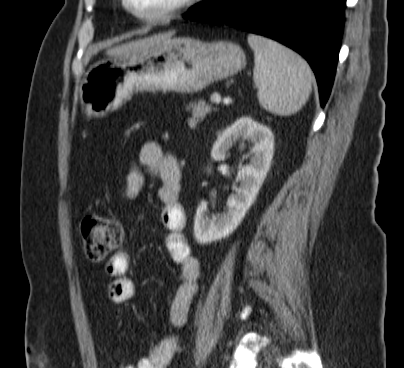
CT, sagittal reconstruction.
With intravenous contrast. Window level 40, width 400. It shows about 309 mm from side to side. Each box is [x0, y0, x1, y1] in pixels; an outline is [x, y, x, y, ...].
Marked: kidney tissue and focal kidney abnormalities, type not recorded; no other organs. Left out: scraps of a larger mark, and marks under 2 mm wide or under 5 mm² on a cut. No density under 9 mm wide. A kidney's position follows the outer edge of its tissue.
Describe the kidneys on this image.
Left kidney tissue: outline [242, 116, 250, 116, 253, 120, 261, 122, 271, 129, 275, 135, 274, 154, 270, 168, 254, 202, 237, 228, 228, 236, 222, 239, 210, 243, 201, 243, 196, 238, 194, 232, 195, 217, 199, 207, 203, 206, 206, 208, 207, 215, 209, 218, 211, 216, 222, 214, 228, 207, 228, 199, 240, 184, 237, 179, 239, 177, 239, 167, 248, 163, 251, 160, 249, 157, 253, 155, 253, 146, 251, 142, 246, 137, 242, 136, 237, 141, 234, 142, 227, 155, 223, 159, 216, 160, 211, 157, 213, 145, 217, 137, 231, 123].
No focal abnormality is marked in the left kidney on this image.